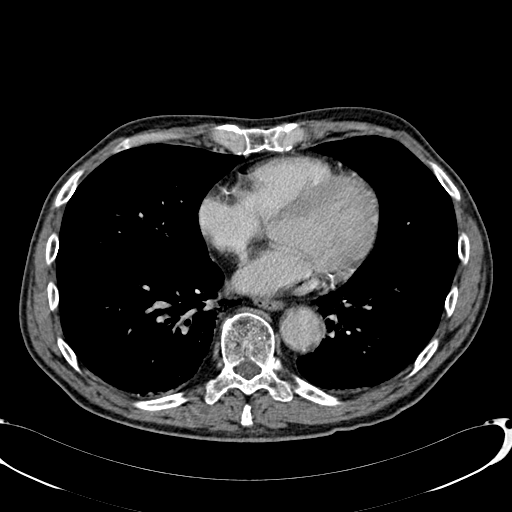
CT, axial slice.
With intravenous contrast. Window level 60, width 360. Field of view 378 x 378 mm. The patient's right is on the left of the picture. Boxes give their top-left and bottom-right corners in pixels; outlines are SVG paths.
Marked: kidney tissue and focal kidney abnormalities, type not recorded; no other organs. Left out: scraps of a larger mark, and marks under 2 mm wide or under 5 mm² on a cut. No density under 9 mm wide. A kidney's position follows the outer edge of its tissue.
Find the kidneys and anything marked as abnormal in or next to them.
No kidney is on this slice, which lies about 11 cm above the level of the kidneys.